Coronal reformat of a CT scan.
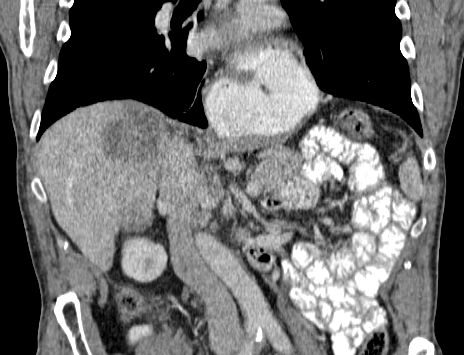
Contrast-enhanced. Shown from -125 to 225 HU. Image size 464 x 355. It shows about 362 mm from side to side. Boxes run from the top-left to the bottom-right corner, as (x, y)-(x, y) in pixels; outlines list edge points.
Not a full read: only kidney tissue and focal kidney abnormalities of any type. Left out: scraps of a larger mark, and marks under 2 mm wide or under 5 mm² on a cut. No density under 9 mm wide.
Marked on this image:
The right renal parenchyma is at (121, 237)-(168, 284). The left kidney is not seen on this cut.
No focal abnormality is marked in the right kidney on this image.